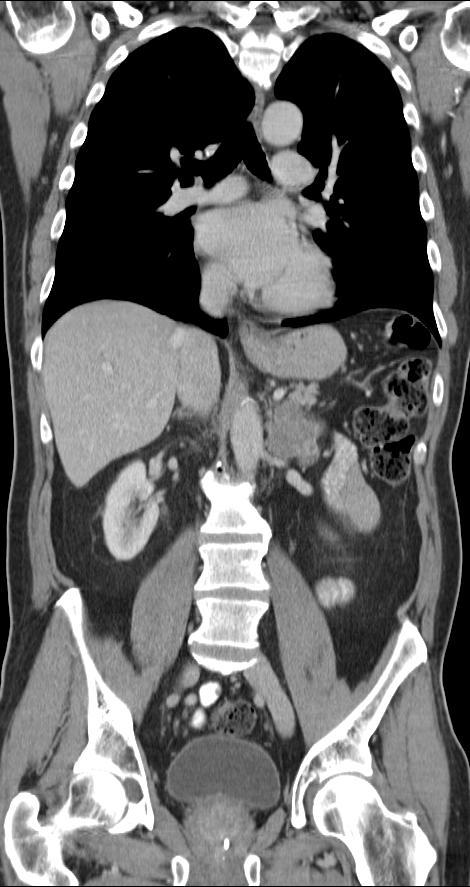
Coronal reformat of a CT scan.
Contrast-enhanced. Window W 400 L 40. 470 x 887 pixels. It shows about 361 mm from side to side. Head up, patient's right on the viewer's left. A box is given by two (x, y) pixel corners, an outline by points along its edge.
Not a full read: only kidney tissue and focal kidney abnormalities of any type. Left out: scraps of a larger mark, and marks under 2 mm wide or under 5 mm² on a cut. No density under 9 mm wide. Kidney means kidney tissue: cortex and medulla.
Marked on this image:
Right kidney tissue: (101, 459)-(161, 563). No left kidney on this image.
No focal abnormality is marked in the right kidney on this image.